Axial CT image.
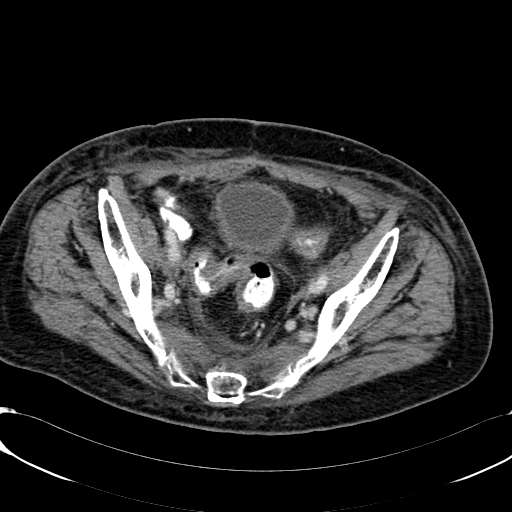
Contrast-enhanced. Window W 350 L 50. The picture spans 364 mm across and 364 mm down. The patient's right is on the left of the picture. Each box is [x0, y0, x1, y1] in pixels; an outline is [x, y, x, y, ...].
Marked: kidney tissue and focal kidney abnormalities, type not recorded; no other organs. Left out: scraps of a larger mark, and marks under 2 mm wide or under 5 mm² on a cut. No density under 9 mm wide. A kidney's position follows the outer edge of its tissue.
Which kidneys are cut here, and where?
The slice lies below the level of the kidneys, by about 10 cm; no kidney tissue is cut.
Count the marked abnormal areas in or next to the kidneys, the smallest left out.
None.